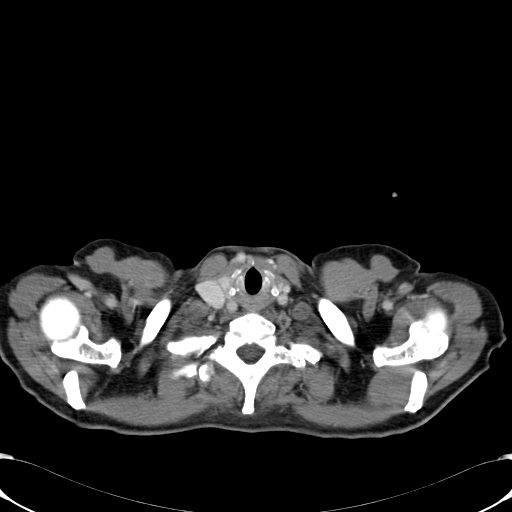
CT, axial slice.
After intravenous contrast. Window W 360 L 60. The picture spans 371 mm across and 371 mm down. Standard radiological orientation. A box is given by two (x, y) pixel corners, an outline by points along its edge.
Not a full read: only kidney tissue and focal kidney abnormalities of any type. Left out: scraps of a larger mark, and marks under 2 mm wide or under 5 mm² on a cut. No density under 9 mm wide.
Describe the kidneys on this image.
This slice is about 30 cm above the level of the kidneys and shows no kidney.